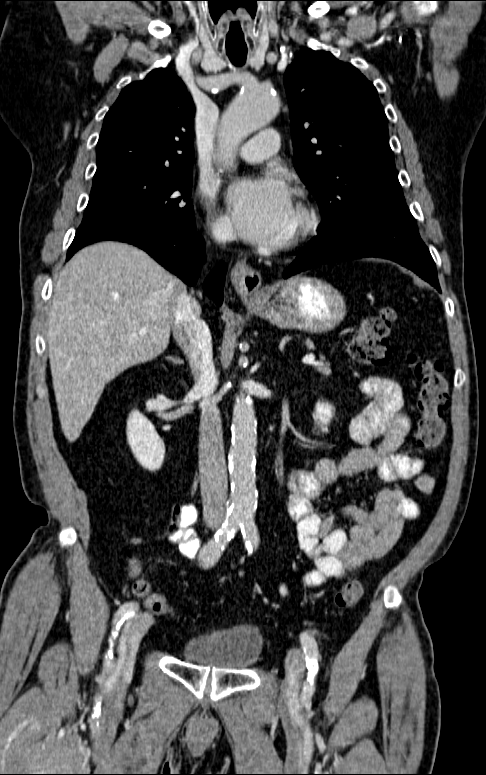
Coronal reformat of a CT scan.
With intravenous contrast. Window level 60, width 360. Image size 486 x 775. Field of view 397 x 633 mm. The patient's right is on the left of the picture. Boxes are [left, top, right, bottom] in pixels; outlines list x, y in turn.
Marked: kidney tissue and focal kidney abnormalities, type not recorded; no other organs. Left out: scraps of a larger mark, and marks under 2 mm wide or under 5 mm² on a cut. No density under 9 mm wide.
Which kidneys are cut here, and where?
The right renal parenchyma is at [126, 410, 165, 472]. No left kidney on this image.
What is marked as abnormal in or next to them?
No focal lesion is recorded in the right kidney on this cut.